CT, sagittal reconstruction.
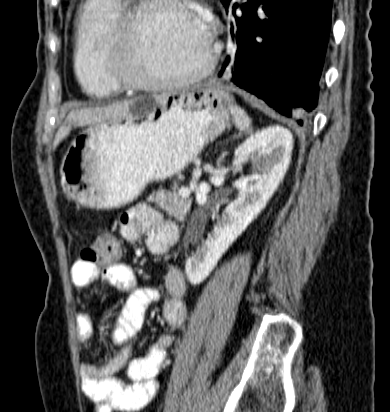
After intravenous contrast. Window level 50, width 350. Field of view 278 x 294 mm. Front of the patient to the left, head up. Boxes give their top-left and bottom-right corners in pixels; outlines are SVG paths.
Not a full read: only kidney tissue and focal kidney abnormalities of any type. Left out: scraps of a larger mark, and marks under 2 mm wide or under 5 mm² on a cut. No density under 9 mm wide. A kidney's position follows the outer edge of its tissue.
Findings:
Left kidney tissue: outline M275 124H279L287 128L293 137L292 157L290 159L288 170L283 178L281 185L278 187L275 194L264 210L234 241L230 248L223 254V256L220 258L210 276L202 282H200L199 284H191L188 281L185 273L187 259L193 255L192 253L201 247L203 242L208 238V236L212 232L217 221L222 215L224 209L237 197L238 188L236 184L238 179L240 177H245L251 172L252 167L249 162H246L244 164V168H231L236 150L243 144L248 137H250L263 128H267Z.
No abnormality is recorded in the left kidney on this cut.